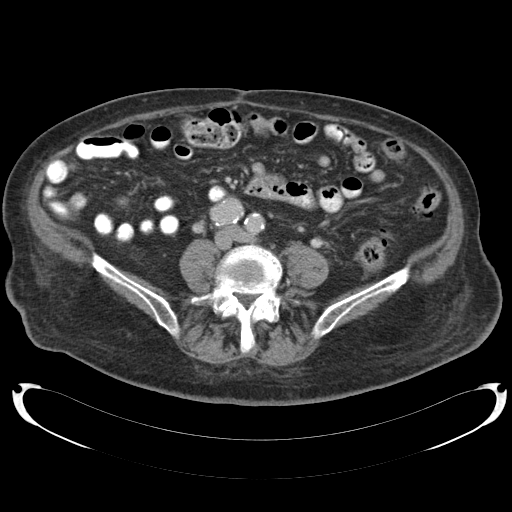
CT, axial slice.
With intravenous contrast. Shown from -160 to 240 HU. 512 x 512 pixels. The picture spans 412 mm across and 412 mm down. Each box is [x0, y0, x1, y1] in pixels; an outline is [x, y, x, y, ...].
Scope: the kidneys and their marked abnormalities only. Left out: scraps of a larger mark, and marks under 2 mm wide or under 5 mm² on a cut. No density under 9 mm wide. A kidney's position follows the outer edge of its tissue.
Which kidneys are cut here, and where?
No kidney is on this slice, which lies roughly 3 cm below the level of the kidneys.
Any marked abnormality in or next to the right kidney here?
No.
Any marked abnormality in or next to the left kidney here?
No.